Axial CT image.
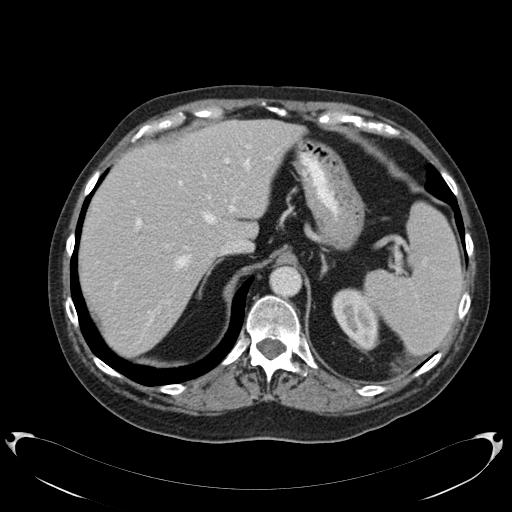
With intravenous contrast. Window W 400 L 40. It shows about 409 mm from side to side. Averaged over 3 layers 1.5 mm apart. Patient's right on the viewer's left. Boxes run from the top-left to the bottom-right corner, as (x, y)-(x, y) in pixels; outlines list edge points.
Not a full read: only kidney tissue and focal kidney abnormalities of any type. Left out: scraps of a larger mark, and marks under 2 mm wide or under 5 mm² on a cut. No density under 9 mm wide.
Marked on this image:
No right kidney on this image. Left kidney tissue: outline (347, 289) (358, 290) (359, 292) (361, 292) (373, 305) (374, 312) (376, 313) (378, 323) (377, 344) (368, 351) (359, 347) (352, 339) (344, 333) (344, 331) (340, 328) (333, 312) (333, 299) (335, 294).
No lesion is recorded in the left kidney on this cut.